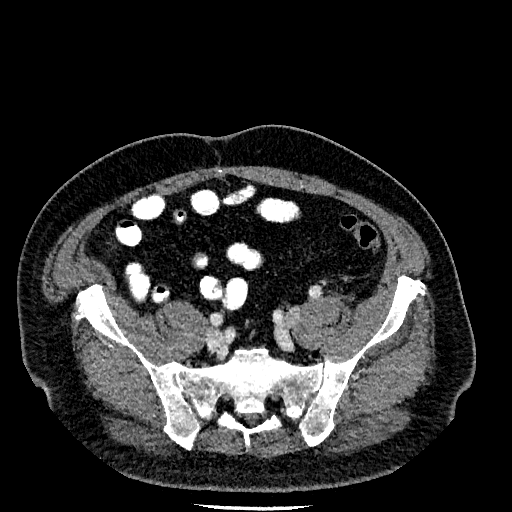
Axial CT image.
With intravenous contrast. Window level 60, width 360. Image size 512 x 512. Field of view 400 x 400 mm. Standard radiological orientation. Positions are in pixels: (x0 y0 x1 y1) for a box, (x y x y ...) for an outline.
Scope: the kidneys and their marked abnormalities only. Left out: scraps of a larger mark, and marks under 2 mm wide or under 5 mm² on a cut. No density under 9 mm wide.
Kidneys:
The slice lies below the level of the kidney, by roughly 7 cm; no kidney tissue is cut.